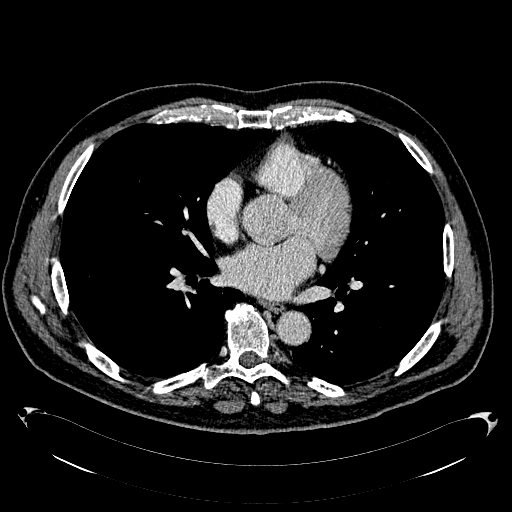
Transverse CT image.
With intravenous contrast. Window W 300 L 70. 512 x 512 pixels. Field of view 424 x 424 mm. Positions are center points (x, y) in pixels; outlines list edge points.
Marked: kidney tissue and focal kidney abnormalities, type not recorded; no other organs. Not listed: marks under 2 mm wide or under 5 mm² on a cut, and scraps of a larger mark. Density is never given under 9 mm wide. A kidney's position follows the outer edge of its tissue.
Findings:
This slice is about 12 cm above the level of the kidney and shows no kidney.